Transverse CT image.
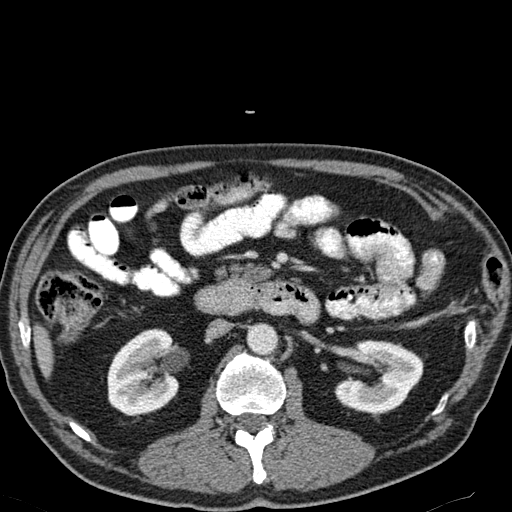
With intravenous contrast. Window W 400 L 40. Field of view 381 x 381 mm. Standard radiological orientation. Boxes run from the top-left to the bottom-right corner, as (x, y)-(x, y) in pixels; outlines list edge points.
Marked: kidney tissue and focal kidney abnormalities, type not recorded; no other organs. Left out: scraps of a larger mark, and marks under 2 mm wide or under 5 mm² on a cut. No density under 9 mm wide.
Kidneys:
Right kidney tissue: (106, 328)-(181, 417), cut through its interpolar region. The left renal parenchyma is at (334, 339)-(425, 416), cut through its interpolar region.
No abnormality is recorded in either kidney on this cut.